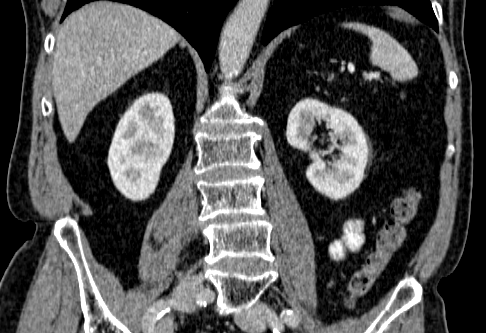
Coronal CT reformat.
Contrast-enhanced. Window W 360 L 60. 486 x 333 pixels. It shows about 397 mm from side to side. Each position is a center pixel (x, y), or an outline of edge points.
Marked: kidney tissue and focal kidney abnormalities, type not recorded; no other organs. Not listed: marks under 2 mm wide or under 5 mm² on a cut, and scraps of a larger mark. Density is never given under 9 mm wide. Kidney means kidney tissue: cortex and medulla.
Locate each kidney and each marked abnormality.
Right kidney tissue: outline (154, 91) (166, 94) (171, 103) (173, 116) (175, 118) (175, 139) (173, 141) (170, 156) (161, 170) (159, 182) (156, 185) (154, 193) (152, 193) (146, 200) (129, 200) (114, 185) (111, 172) (108, 167) (108, 152) (111, 148) (114, 133) (122, 116) (133, 104) (134, 101) (136, 101) (146, 92). Left kidney tissue: outline (307, 97) (312, 97) (318, 101) (323, 101) (327, 105) (331, 105) (336, 108) (341, 108) (348, 112) (356, 119) (366, 136) (368, 145) (368, 160) (362, 182) (358, 188) (344, 200) (331, 200) (328, 197) (325, 197) (322, 193) (319, 193) (313, 188) (306, 175) (307, 167) (312, 162) (313, 153) (316, 152) (323, 158) (327, 167) (333, 167) (335, 164) (334, 160) (339, 155) (339, 147) (341, 143) (339, 139) (336, 138) (330, 131) (328, 126) (323, 121) (321, 123) (317, 123) (313, 126) (314, 127) (312, 136) (309, 141) (310, 143) (306, 144) (310, 145) (310, 148) (307, 151) (302, 149) (296, 149) (291, 145) (286, 138) (288, 116) (292, 108) (298, 101) (302, 101).
No focal abnormality is marked in either kidney on this image.